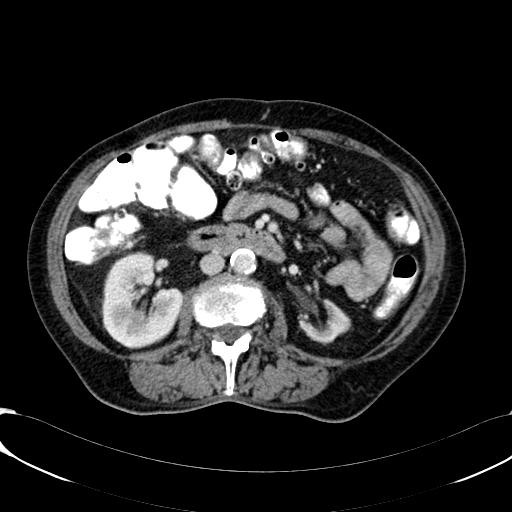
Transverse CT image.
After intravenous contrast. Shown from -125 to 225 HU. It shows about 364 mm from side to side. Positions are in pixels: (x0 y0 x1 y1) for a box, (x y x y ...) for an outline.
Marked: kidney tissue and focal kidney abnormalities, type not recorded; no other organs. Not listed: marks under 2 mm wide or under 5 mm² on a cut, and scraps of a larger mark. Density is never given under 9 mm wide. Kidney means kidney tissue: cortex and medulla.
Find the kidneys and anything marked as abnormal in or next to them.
Right kidney tissue: outline (126 256 150 256 153 258 153 283 149 285 136 284 132 287 135 298 134 305 146 316 149 316 153 312 154 297 161 291 177 289 180 290 179 292 183 295 180 311 172 330 161 340 155 341 142 347 126 346 117 342 114 340 114 338 106 329 106 327 104 327 103 294 104 290 106 290 107 278 109 278 114 265), cut through its interpolar region. Left kidney tissue: outline (324 300 331 300 331 302 334 303 333 304 334 305 337 305 336 307 347 316 350 322 349 330 336 337 330 343 317 342 312 340 305 330 304 332 299 326 299 316 300 318 301 316 306 316 307 322 307 323 308 322 308 319 311 326 311 323 316 328 323 328 327 324 327 322 328 323 329 322 328 308 326 305 324 307), at the level of its interpolar region.
No focal abnormality is recorded in either kidney on this cut.